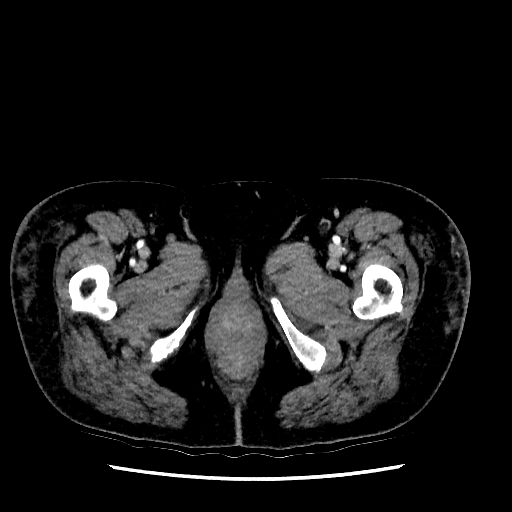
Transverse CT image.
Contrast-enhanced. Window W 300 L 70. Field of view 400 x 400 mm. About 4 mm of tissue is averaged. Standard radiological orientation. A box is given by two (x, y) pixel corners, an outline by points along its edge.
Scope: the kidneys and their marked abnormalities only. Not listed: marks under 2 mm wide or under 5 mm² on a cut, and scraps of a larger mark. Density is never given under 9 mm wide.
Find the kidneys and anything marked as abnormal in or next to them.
This slice is about 19 cm below the level of the kidneys and shows no kidney.